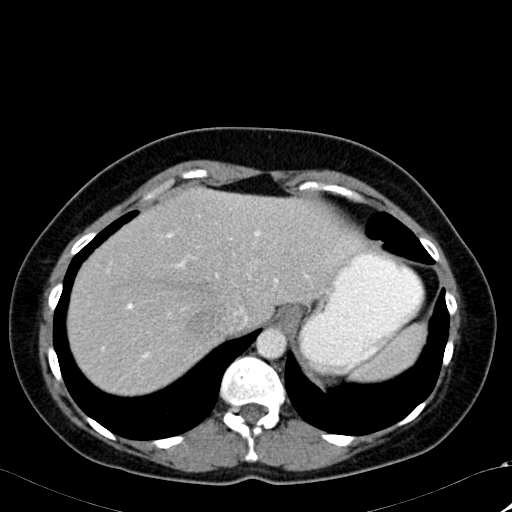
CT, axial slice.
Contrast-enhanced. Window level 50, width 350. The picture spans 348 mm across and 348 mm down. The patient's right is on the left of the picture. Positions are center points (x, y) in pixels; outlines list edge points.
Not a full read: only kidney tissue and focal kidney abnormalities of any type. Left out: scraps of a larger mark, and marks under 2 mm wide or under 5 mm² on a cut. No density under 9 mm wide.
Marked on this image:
The slice lies above the level of the kidneys, by less than 3 cm; no kidney tissue is cut.